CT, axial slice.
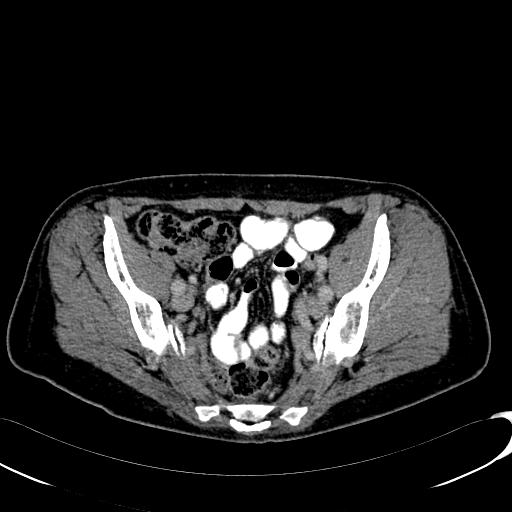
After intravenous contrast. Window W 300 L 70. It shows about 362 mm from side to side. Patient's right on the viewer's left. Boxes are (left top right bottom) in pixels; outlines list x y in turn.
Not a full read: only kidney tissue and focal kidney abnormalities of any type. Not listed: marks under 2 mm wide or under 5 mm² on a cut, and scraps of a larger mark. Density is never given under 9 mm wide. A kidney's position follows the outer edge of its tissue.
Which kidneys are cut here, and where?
No kidney is on this slice, which lies roughly 12 cm below the level of the kidneys.
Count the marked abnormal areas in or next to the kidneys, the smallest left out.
None.